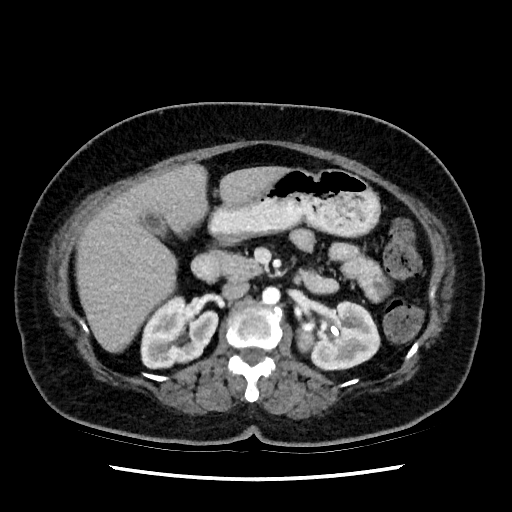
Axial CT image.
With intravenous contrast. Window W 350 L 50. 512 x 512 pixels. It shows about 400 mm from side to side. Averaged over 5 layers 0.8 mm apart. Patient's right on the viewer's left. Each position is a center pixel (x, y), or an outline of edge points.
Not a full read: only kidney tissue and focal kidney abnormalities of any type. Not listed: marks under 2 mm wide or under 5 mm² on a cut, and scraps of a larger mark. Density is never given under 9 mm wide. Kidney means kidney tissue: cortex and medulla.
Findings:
Right kidney tissue: outline (178, 297) (183, 298) (184, 302) (186, 303) (185, 329) (184, 332) (181, 333) (172, 343) (175, 346) (182, 347) (184, 344) (191, 341) (191, 339) (189, 338) (189, 328) (191, 327) (187, 324) (188, 317) (190, 319) (195, 320) (205, 312) (212, 311) (218, 315) (218, 326) (216, 328) (215, 333) (212, 335) (210, 342) (206, 345) (204, 351) (195, 360) (184, 362) (183, 364) (176, 364) (172, 367) (164, 367) (163, 369) (150, 369) (145, 365) (145, 363) (142, 360) (142, 340) (143, 334) (145, 333) (146, 325) (159, 308) (169, 301) (173, 300) (174, 298). Left kidney tissue: in two parts, outline (301, 331) (311, 334) (313, 337) (312, 344) (308, 345) (311, 346) (310, 351) (308, 352) (301, 351) (300, 348) (298, 347) (297, 343) (298, 338) (297, 337) (298, 333) and outline (344, 301) (356, 303) (357, 305) (364, 307) (369, 312) (372, 320) (374, 321) (376, 329) (378, 330) (380, 347) (378, 352) (370, 360) (363, 362) (360, 365) (343, 370) (320, 369) (312, 362) (312, 348) (319, 340) (329, 340) (330, 342) (335, 344) (343, 338) (345, 329) (342, 325) (342, 321) (339, 319) (337, 306) (338, 303), at the level of its middle third.
No focal abnormality is marked in either kidney on this image.